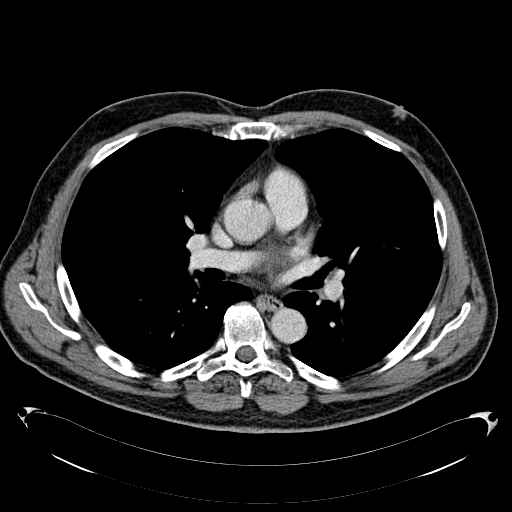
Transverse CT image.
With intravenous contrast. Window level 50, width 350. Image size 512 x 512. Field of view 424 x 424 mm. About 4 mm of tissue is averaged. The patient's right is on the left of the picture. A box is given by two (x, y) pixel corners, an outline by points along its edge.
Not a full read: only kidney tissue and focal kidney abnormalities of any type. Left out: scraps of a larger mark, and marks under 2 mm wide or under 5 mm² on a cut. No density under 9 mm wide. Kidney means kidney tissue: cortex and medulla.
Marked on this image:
No kidney is on this slice, which lies roughly 15 cm above the level of the kidney.